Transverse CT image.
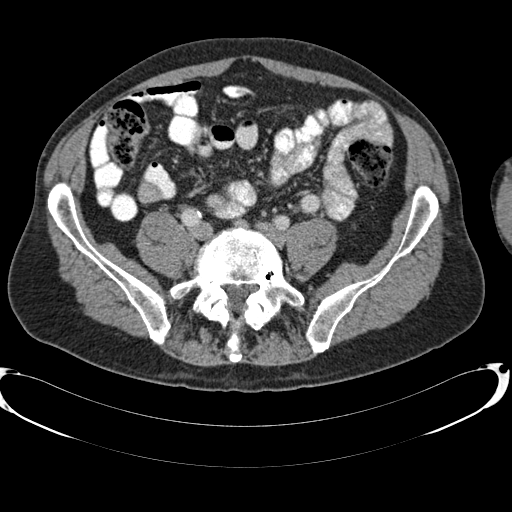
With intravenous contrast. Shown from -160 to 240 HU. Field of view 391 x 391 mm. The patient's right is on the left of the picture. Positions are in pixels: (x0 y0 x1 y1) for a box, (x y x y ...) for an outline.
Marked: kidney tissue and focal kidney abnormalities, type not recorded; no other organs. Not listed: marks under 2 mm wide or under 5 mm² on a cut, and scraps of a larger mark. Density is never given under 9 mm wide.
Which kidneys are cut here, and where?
The slice lies below the level of the kidneys, by roughly 4 cm; no kidney tissue is cut.
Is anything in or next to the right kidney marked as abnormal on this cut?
No.
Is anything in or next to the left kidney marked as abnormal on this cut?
No.